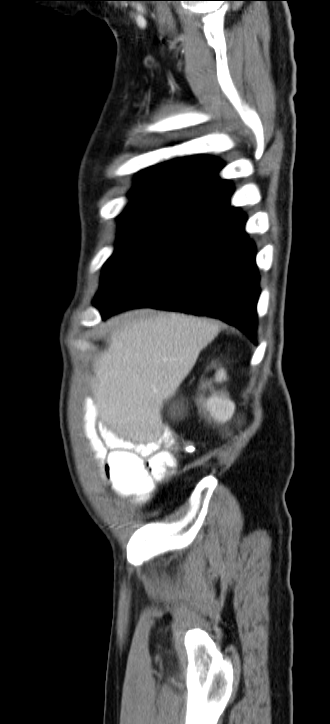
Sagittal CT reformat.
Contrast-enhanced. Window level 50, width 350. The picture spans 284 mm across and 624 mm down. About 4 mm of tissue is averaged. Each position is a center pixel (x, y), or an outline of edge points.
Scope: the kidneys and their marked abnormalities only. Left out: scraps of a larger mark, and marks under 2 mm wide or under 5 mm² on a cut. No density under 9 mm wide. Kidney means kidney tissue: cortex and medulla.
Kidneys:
Right kidney tissue: in two parts, outline (208, 385) (212, 385) (219, 390) (223, 390) (232, 398) (235, 407) (235, 416) (230, 421) (225, 423) (218, 423) (213, 421) (212, 413) (208, 409) (209, 406) (207, 404) (206, 400) (205, 399) (197, 400) (196, 398) (198, 390) (200, 388) (206, 387) and center (220, 376).
24 x 20 mm lesion of the right kidney, anterior part, at center (176, 408); separate from the kidney tissue on this cut, joined to it elsewhere; mean about 0 HU. The right kidney has a lesion of 46 x 26 mm, outline (200, 400) (207, 400) (207, 402) (209, 404) (209, 408) (212, 411) (213, 420) (218, 424) (232, 422) (234, 420) (237, 420) (240, 416) (243, 416) (244, 425) (241, 428) (237, 428) (233, 424) (230, 428) (230, 429) (235, 434) (238, 435) (234, 435) (230, 439) (223, 440) (221, 438) (222, 435) (219, 429) (213, 428) (200, 419) (198, 416) (197, 407) (195, 404) (195, 401); about 15 HU inside, hypodense to the adjacent parenchyma (105 HU).